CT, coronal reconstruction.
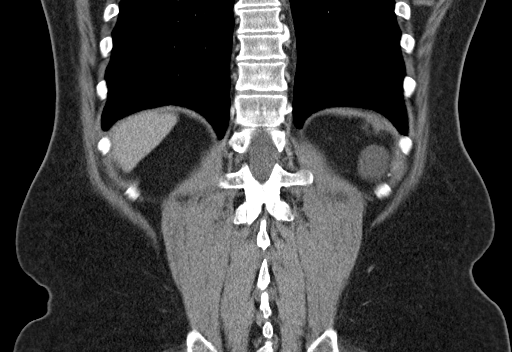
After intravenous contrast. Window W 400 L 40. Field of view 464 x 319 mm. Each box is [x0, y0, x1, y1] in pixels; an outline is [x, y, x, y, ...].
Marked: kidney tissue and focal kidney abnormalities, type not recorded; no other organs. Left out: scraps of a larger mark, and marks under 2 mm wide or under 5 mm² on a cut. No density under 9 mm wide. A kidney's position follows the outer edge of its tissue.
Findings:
The right kidney is not seen on this cut. On the left, this cut meets only the abnormality; it joins the kidney tissue on other slices.
- Abnormality of the left kidney, 32 x 28 mm, at [358, 144, 389, 179]; average density 0 HU, close to water in density.